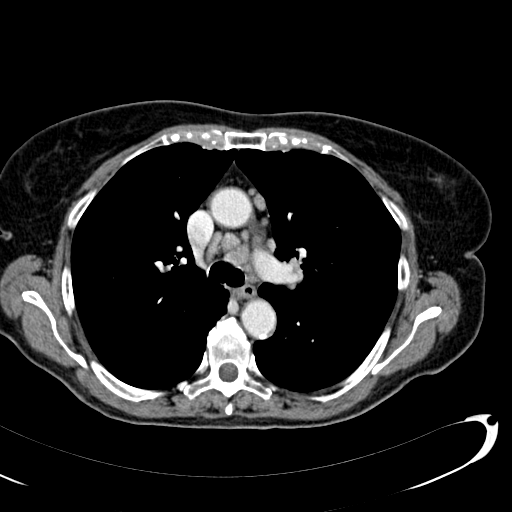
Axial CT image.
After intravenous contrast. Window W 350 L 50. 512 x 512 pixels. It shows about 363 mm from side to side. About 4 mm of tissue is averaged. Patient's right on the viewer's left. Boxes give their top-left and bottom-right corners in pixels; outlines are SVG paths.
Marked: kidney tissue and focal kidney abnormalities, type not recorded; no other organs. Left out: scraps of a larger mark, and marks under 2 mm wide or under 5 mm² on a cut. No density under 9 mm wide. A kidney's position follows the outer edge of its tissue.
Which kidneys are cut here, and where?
This slice is about 17 cm above the level of the kidneys and shows no kidney.
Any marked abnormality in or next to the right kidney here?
No.
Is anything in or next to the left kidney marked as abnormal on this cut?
No.